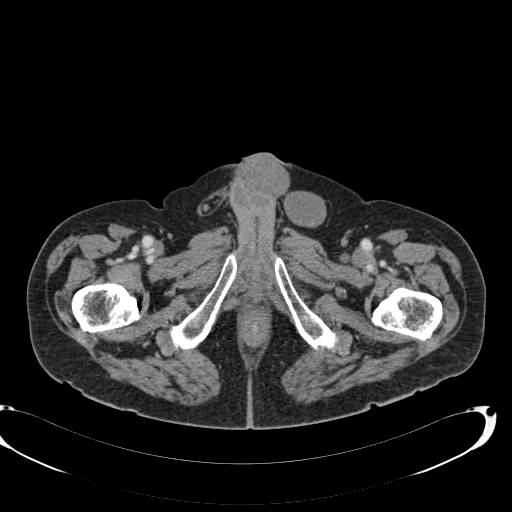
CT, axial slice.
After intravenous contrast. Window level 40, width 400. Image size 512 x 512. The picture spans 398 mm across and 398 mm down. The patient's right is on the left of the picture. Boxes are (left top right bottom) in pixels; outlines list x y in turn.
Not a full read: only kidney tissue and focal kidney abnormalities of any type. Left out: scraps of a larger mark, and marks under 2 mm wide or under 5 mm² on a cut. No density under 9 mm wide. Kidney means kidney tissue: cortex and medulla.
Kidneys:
This slice is roughly 24 cm below the level of the kidneys and shows no kidney.